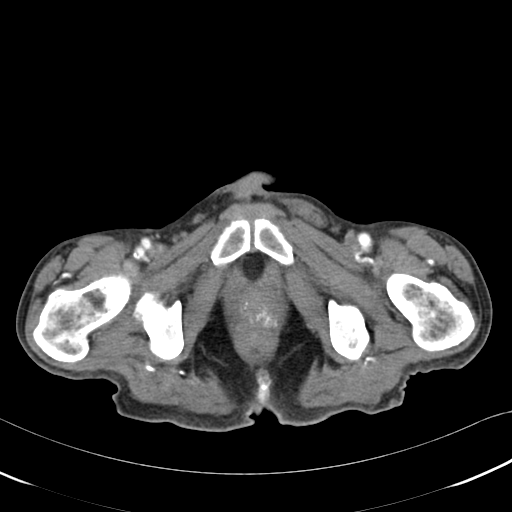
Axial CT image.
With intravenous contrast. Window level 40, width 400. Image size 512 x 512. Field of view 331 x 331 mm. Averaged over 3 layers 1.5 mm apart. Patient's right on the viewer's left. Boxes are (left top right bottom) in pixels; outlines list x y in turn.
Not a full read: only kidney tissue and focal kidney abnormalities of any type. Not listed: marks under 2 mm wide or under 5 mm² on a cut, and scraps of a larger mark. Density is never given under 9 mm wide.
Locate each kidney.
The slice lies below the level of the kidneys, by about 22 cm; no kidney tissue is cut.
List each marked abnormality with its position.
None.